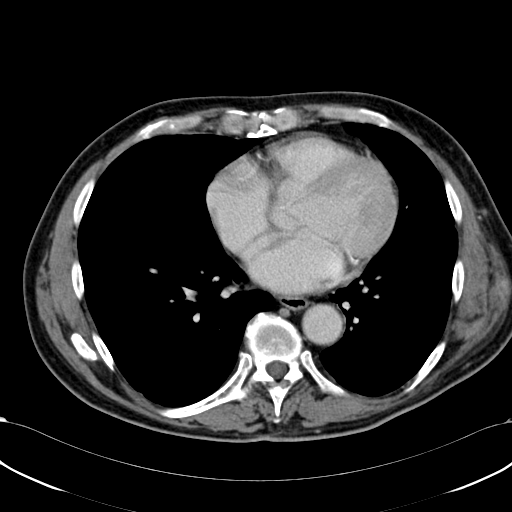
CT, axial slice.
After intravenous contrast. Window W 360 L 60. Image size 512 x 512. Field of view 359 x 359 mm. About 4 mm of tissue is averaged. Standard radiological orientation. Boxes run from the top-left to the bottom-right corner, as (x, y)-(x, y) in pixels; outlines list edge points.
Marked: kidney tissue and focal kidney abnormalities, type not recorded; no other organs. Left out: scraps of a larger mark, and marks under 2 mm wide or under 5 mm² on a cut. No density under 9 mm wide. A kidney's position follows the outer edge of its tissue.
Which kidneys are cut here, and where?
No kidney is on this slice, which lies about 12 cm above the level of the kidneys.
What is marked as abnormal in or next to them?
None.